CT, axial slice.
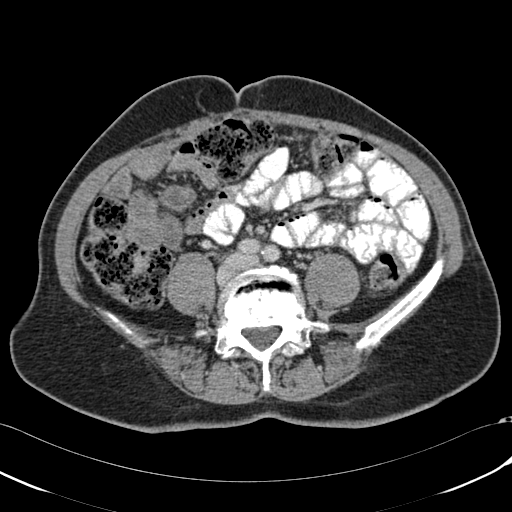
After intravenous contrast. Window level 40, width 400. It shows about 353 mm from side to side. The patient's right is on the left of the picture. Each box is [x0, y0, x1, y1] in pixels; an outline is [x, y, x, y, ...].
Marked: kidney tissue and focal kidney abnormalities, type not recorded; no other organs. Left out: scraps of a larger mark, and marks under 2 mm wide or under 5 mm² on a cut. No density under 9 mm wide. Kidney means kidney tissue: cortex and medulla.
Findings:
No kidney is on this slice, which lies about 3 cm below the level of the kidneys.